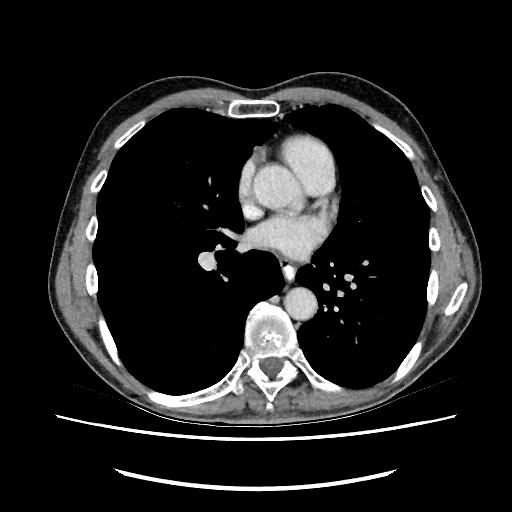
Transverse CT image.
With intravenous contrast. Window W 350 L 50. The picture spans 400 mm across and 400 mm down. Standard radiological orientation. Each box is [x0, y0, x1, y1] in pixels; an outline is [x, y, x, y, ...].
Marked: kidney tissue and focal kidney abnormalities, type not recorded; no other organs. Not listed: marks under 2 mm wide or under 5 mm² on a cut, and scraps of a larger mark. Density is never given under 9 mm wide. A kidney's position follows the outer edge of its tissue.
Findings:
No kidney is on this slice, which lies about 11 cm above the level of the kidneys.